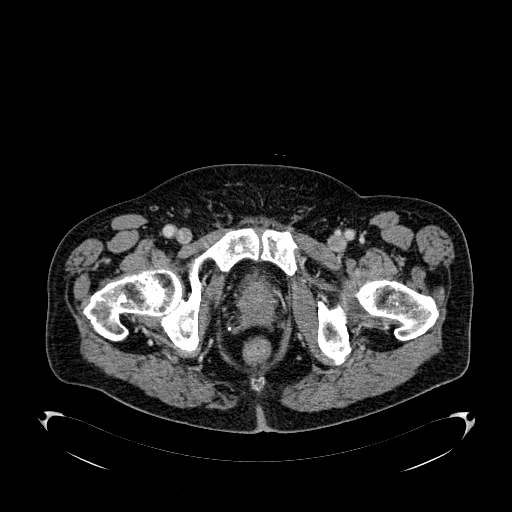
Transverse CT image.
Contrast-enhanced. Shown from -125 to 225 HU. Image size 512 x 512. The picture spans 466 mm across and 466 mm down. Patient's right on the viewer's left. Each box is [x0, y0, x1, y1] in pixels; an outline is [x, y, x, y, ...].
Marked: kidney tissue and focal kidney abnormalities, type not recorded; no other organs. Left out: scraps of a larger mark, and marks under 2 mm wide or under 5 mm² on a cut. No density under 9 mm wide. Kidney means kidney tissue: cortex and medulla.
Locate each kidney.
The slice lies below the level of the kidneys, by roughly 23 cm; no kidney tissue is cut.
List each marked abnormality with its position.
None.